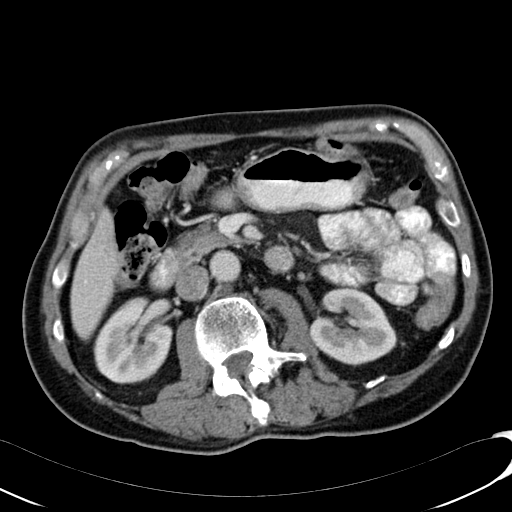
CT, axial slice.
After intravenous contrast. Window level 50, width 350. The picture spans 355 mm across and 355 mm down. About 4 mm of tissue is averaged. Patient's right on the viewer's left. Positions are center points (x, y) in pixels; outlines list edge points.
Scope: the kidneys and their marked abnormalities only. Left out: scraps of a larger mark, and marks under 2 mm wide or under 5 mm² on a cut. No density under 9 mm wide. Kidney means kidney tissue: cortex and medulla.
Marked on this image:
Right kidney tissue: outline (135, 299) (145, 300) (145, 305) (140, 313) (139, 319) (136, 324) (126, 336) (126, 342) (137, 350) (140, 351) (144, 348) (148, 337) (152, 332) (160, 326) (167, 326) (170, 328) (171, 331) (168, 351) (163, 361) (150, 375) (131, 382) (117, 382) (105, 375) (98, 367) (97, 343) (101, 332) (110, 320) (121, 308), at the level of its mid portion. Left kidney tissue: outline (340, 290) (356, 290) (362, 292) (368, 296) (383, 311) (390, 327) (394, 329) (396, 335) (396, 343) (393, 347) (376, 358) (358, 364) (351, 364) (340, 361) (334, 356) (330, 355) (317, 344) (311, 335) (311, 328) (316, 320) (324, 317) (329, 317) (338, 328) (346, 332) (352, 333) (357, 331) (357, 324) (347, 311) (342, 308) (327, 307) (325, 304) (325, 297) (330, 292); the slice crosses its mid portion.
No abnormality is recorded in either kidney on this cut.